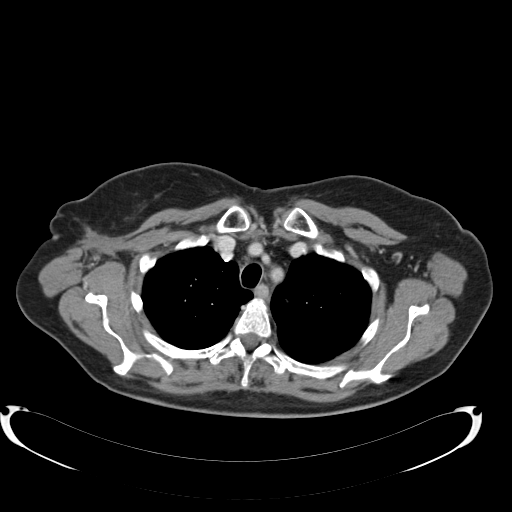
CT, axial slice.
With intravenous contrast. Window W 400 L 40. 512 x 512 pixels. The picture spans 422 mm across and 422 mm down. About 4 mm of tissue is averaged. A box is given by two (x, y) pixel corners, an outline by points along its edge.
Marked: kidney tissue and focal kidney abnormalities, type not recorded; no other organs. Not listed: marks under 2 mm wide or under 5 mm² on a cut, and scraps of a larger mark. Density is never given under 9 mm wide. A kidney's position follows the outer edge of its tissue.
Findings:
The slice lies above the level of the kidneys, by roughly 19 cm; no kidney tissue is cut.